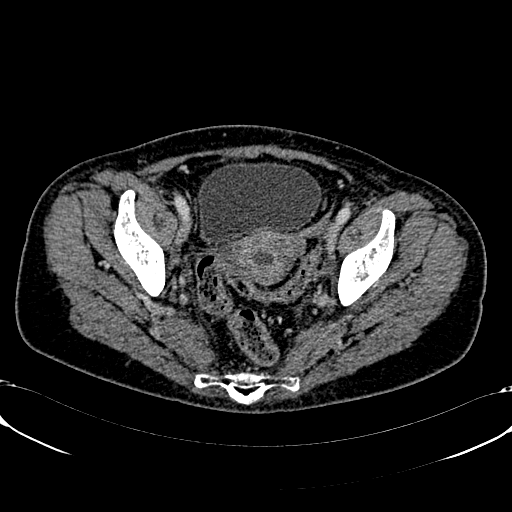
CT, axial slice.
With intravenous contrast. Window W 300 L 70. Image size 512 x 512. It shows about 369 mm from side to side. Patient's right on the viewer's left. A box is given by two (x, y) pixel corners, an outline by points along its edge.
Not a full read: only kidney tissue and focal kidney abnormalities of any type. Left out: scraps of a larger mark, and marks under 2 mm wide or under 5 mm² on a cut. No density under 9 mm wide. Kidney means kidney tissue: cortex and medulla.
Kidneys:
No kidney is on this slice, which lies about 12 cm below the level of the kidneys.